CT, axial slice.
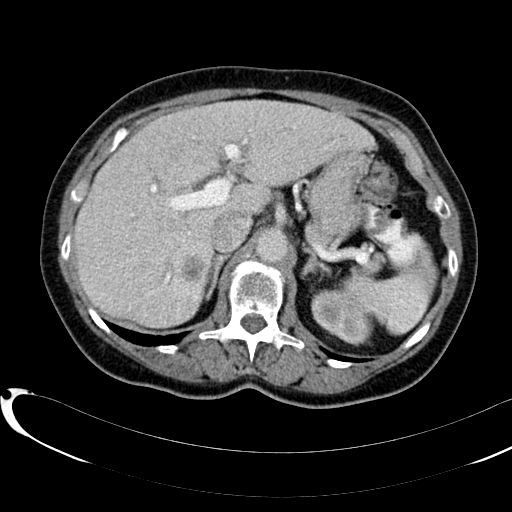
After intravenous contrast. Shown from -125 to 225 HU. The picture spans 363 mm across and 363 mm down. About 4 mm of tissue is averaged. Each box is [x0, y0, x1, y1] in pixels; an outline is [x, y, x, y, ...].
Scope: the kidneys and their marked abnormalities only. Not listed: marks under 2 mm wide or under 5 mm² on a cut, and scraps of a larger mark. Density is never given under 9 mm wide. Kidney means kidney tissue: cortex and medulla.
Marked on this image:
The right kidney is not seen on this cut. Left kidney tissue: [310, 289, 373, 346], at the level of its upper third.
No focal lesion is recorded in the left kidney on this cut.